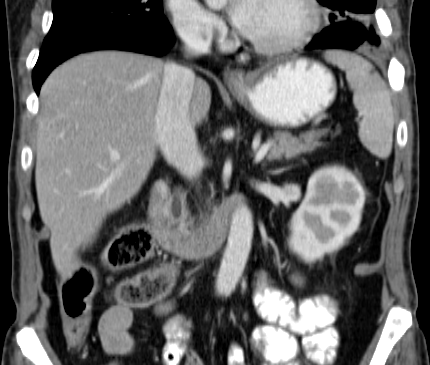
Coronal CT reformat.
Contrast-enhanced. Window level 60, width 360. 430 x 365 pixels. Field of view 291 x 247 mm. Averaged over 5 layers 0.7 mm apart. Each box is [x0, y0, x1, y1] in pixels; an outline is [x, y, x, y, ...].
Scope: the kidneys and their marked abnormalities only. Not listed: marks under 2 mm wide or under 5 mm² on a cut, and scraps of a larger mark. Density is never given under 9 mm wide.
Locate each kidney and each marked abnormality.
No right kidney on this image. Left kidney [287, 164, 366, 265].
No focal abnormality is marked in the left kidney on this image.